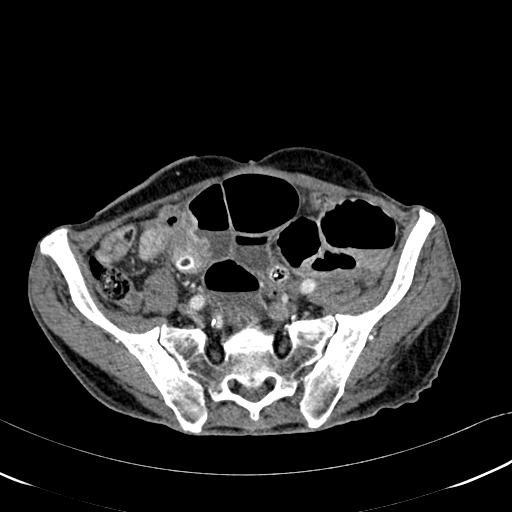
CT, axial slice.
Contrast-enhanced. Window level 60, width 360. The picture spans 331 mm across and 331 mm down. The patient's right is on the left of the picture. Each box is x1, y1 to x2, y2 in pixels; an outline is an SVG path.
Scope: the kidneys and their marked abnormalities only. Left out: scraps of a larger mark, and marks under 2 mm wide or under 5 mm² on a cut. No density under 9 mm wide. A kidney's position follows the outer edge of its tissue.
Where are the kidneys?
No kidney is on this slice, which lies roughly 11 cm below the level of the kidneys.
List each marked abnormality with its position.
None.